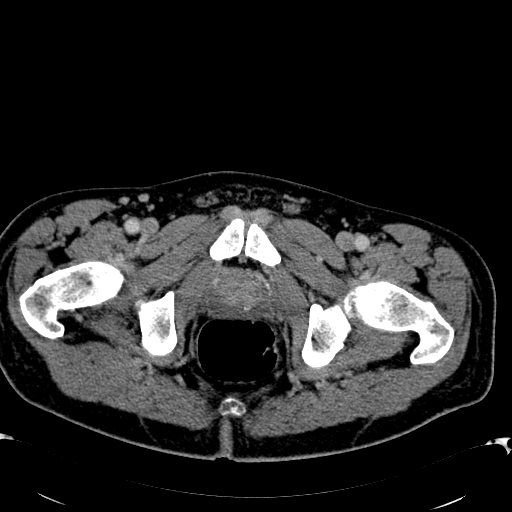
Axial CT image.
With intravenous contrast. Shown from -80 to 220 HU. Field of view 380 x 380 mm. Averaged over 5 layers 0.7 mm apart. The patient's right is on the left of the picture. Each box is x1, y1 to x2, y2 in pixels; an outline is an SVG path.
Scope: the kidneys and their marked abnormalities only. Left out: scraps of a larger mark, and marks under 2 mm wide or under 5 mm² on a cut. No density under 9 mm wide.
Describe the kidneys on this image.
No kidney is on this slice, which lies about 12 cm below the level of the kidneys.